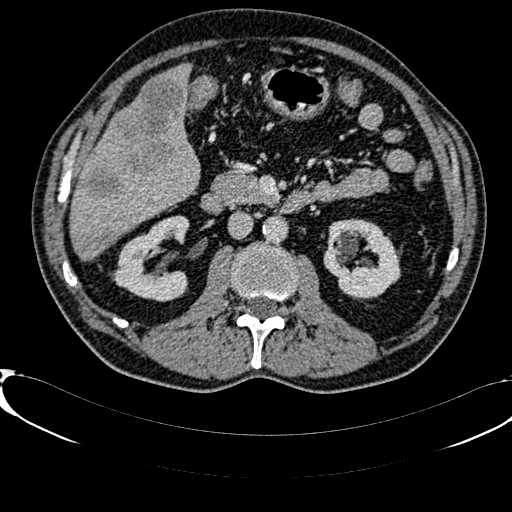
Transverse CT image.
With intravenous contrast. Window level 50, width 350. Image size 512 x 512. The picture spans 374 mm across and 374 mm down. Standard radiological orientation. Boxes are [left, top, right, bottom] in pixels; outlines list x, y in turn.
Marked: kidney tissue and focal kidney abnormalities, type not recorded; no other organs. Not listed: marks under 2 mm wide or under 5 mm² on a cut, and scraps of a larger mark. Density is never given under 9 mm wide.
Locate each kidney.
The right renal parenchyma is at [114, 214, 191, 303]. Left kidney [322, 218, 402, 300].
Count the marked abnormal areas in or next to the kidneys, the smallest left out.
Two.
- Marked area at the sinus of the left kidney, at [341, 233, 358, 253]; as with every area marked in the sinus, lesion and collecting system are not told apart; mean about 10 HU, near water density.
- Marked area at the sinus of the left kidney, at [361, 257, 376, 268].
No abnormality is recorded in the right kidney on this cut.